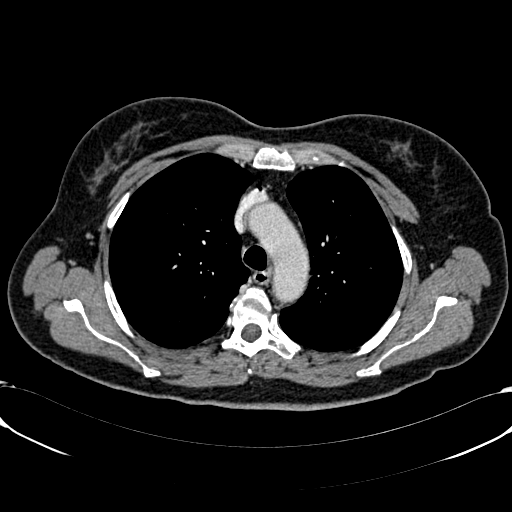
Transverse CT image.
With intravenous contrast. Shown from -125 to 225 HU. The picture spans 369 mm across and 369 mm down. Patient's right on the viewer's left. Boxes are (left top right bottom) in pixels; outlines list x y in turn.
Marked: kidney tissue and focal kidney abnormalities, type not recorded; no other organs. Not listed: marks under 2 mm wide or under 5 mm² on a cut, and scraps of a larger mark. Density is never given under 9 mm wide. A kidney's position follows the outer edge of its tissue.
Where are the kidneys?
No kidney is on this slice, which lies roughly 18 cm above the level of the kidneys.
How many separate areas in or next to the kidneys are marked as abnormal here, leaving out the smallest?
None.